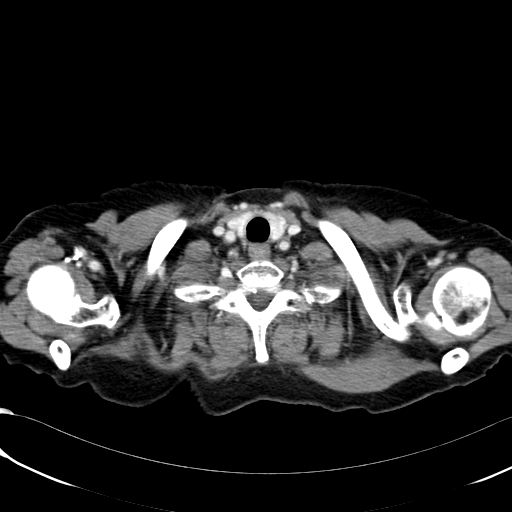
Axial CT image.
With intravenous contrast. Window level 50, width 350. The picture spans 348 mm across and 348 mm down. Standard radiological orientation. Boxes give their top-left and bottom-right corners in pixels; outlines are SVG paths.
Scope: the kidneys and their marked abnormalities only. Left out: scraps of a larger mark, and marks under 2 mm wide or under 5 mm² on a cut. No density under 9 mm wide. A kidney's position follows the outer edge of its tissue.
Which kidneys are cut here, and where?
No kidney is on this slice, which lies about 27 cm above the level of the kidneys.
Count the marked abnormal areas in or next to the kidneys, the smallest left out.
None.